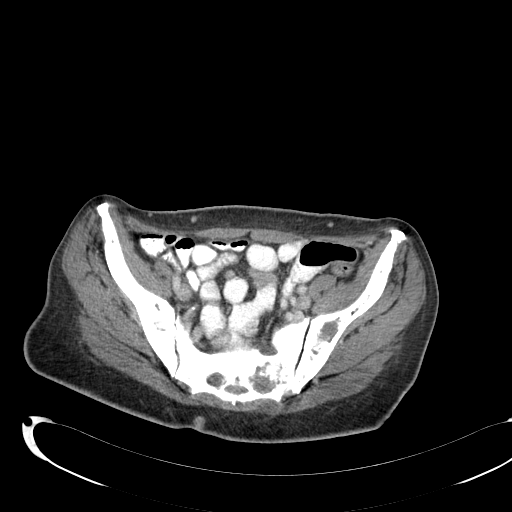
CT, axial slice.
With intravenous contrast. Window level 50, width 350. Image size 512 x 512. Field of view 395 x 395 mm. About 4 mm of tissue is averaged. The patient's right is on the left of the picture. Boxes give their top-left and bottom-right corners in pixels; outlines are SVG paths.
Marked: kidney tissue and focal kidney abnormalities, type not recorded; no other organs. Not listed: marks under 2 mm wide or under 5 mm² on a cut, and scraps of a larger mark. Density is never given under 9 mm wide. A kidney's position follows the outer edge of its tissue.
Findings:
The slice lies below the level of the kidneys, by about 7 cm; no kidney tissue is cut.